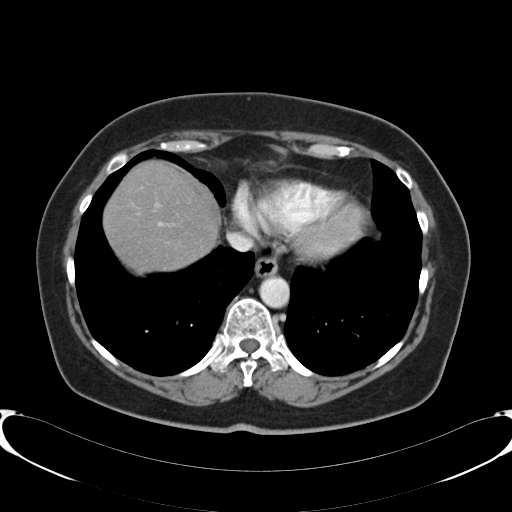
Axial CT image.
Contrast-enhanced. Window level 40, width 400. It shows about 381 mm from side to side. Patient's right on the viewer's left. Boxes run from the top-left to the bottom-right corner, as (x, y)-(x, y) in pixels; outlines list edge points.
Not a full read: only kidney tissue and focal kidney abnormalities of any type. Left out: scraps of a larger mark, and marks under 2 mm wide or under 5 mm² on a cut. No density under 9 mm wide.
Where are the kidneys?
This slice is about 6 cm above the level of the kidneys and shows no kidney.
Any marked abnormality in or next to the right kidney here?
No.
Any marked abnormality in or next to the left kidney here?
No.